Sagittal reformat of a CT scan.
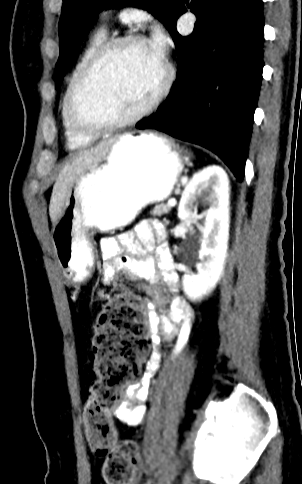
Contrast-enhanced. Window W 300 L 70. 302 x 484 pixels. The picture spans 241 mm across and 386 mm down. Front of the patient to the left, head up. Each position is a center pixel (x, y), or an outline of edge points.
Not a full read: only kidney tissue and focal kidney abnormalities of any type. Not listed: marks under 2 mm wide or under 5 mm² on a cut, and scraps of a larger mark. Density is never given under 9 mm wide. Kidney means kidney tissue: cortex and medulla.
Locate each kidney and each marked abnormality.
Left kidney tissue: outline (208, 165) (218, 165) (227, 176) (231, 216) (228, 233) (228, 247) (226, 251) (225, 268) (221, 271) (216, 286) (207, 295) (198, 299) (191, 299) (184, 294) (183, 276) (185, 274) (196, 274) (198, 272) (197, 264) (200, 260) (201, 248) (201, 235) (199, 229) (202, 223) (199, 214) (200, 212) (205, 210) (206, 207) (203, 205) (204, 201) (202, 199) (197, 199) (192, 215) (192, 220) (182, 221) (178, 218) (178, 205) (192, 176) (201, 168).
The left kidney shows no marked abnormality here.